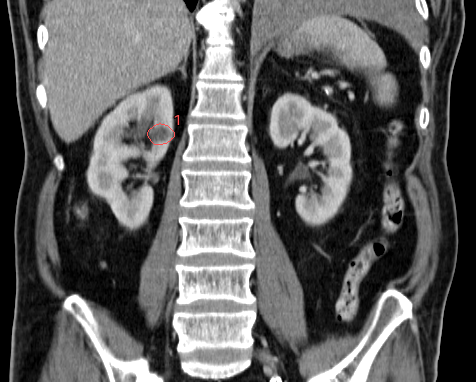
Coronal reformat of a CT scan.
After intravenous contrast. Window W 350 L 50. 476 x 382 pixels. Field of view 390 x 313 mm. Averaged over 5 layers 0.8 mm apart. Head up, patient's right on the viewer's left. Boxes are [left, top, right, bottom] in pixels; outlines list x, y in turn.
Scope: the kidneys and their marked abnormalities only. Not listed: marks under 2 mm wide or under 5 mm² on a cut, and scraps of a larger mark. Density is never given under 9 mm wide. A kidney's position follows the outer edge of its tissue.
Right kidney tissue: in two parts, outline [154, 84, 164, 84, 170, 91, 173, 102, 173, 131, 162, 126, 155, 127, 153, 123, 146, 119, 142, 119, 140, 121, 133, 122, 125, 129, 124, 136, 122, 138, 124, 143, 127, 146, 137, 148, 141, 151, 141, 155, 138, 157, 127, 159, 124, 162, 123, 164, 127, 172, 127, 177, 122, 183, 121, 186, 129, 197, 132, 197, 135, 192, 144, 185, 149, 185, 153, 189, 152, 207, 147, 216, 146, 221, 137, 229, 127, 229, 120, 223, 109, 206, 109, 204, 104, 199, 101, 199, 92, 192, 87, 181, 87, 172, 91, 163, 93, 143, 96, 134, 105, 118, 125, 99, 137, 92, 144, 91] and outline [170, 139, 171, 143, 168, 147, 167, 153, 153, 169, 148, 169, 147, 163, 143, 158, 143, 154, 148, 152, 152, 148, 154, 143, 166, 142]. Left kidney tissue: outline [287, 93, 299, 95, 306, 99, 313, 106, 330, 113, 335, 117, 338, 126, 346, 132, 351, 143, 352, 180, 346, 198, 342, 203, 341, 208, 334, 217, 323, 225, 310, 226, 305, 223, 297, 212, 296, 198, 300, 194, 306, 196, 308, 196, 311, 193, 316, 195, 320, 194, 321, 188, 324, 183, 321, 174, 324, 175, 328, 169, 328, 161, 324, 156, 323, 151, 313, 144, 312, 134, 310, 132, 301, 132, 295, 141, 284, 150, 280, 150, 274, 145, 273, 140, 270, 136, 271, 110, 277, 99].
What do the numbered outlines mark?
1. The right kidney has a focal lesion of 20 mm, medial part, attenuation near 20 HU, darker than the nearby kidney tissue (about 105 HU).